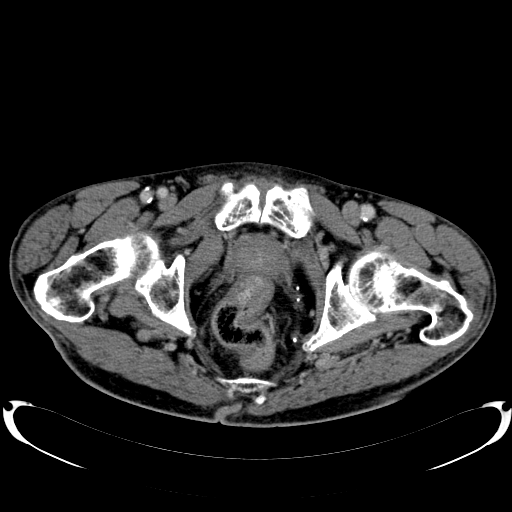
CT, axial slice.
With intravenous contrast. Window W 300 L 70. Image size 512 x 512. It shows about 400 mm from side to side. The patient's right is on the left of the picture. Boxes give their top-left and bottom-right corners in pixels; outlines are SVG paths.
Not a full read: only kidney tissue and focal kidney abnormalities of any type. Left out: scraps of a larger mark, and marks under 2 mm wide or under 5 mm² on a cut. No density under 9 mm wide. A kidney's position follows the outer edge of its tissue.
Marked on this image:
No kidney is on this slice, which lies about 16 cm below the level of the kidneys.